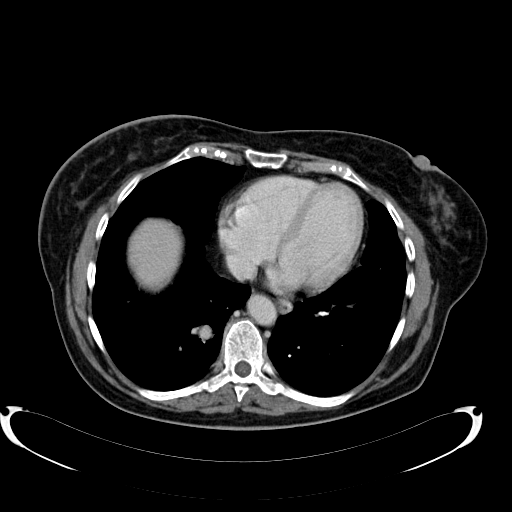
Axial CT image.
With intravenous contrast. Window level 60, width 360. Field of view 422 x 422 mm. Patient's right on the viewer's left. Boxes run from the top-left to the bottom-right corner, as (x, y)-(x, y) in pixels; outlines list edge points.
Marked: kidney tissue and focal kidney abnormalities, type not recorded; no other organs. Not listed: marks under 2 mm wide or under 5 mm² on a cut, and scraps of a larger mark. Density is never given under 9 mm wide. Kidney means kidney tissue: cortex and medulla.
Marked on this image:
The slice lies above the level of the kidneys, by about 7 cm; no kidney tissue is cut.